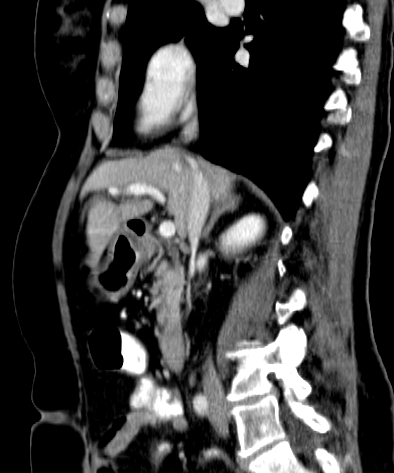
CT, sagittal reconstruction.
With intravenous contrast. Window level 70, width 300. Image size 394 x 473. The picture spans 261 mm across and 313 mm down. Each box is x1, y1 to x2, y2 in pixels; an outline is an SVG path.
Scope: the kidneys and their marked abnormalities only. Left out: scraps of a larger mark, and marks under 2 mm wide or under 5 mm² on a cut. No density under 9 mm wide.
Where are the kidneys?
Right kidney tissue: x1=218 y1=213 x2=265 y2=254.
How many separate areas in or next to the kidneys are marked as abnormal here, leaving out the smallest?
None.
No focal abnormality is marked in the right kidney on this image.